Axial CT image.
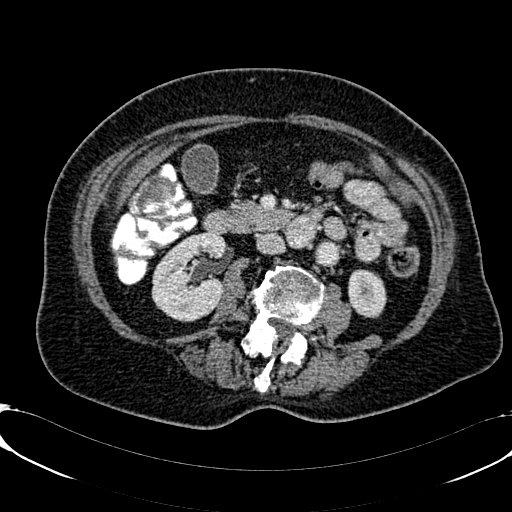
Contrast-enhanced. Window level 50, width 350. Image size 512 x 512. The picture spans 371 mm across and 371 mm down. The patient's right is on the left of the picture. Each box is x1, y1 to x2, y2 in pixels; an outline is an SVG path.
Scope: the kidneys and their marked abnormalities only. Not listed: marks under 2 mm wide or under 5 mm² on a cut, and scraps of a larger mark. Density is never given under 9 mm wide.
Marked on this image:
The right renal parenchyma is at x1=150 y1=231 x2=228 y2=324, at the level of its interpolar region. The left renal parenchyma is at x1=346 y1=267 x2=388 y2=320; the slice crosses its lower pole.
No focal abnormality is marked in either kidney on this image.